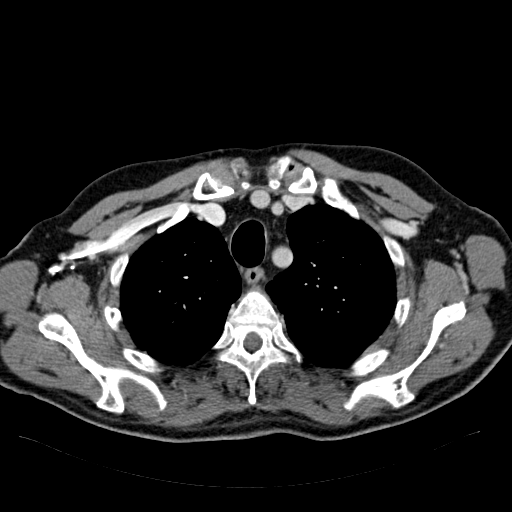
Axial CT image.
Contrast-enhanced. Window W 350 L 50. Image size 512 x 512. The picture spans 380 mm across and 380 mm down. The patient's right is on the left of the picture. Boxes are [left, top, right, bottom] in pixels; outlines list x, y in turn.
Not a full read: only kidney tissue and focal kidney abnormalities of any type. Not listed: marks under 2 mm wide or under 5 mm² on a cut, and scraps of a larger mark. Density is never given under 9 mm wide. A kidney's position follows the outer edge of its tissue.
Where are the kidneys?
This slice is about 22 cm above the level of the kidneys and shows no kidney.
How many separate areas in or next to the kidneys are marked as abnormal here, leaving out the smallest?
None.